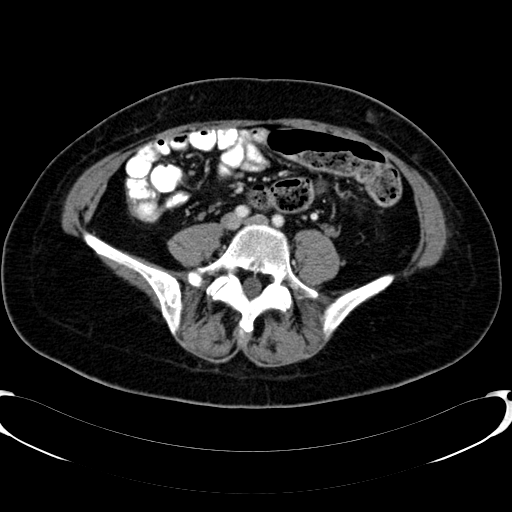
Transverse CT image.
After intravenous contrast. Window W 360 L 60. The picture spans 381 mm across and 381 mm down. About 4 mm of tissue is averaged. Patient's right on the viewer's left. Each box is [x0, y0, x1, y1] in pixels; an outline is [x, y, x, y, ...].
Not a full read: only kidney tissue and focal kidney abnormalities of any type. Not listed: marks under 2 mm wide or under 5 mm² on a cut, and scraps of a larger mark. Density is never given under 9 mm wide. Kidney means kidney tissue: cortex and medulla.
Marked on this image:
No kidney is on this slice, which lies about 3 cm below the level of the kidneys.